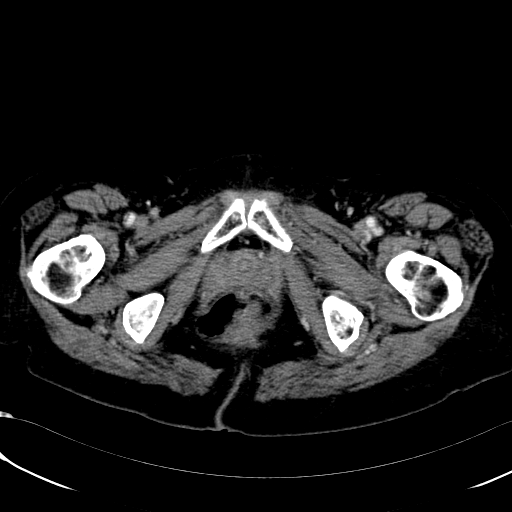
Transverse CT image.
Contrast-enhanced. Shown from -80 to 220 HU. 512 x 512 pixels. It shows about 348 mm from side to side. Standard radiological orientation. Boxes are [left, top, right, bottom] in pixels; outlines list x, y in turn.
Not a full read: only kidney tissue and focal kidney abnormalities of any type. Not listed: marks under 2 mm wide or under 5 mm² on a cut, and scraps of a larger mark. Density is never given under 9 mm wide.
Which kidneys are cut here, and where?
The slice lies below the level of the kidneys, by roughly 19 cm; no kidney tissue is cut.
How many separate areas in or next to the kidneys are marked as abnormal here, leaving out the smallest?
None.